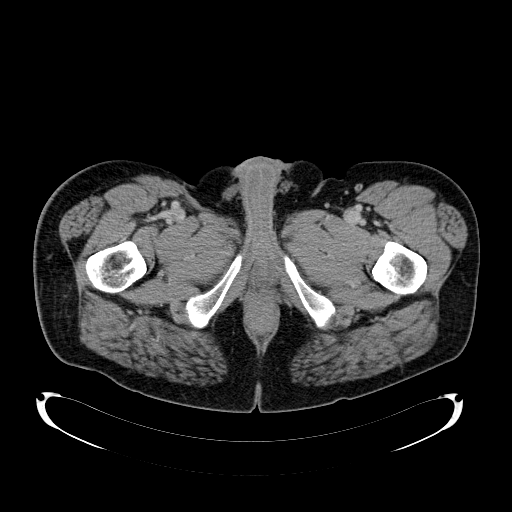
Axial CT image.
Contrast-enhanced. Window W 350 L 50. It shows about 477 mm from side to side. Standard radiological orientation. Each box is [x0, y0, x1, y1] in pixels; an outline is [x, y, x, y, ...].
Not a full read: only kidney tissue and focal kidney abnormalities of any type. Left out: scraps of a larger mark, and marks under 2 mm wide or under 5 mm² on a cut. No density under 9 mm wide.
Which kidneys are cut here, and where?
The slice lies below the level of the kidneys, by about 26 cm; no kidney tissue is cut.
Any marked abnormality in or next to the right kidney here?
No.
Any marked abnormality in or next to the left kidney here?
No.